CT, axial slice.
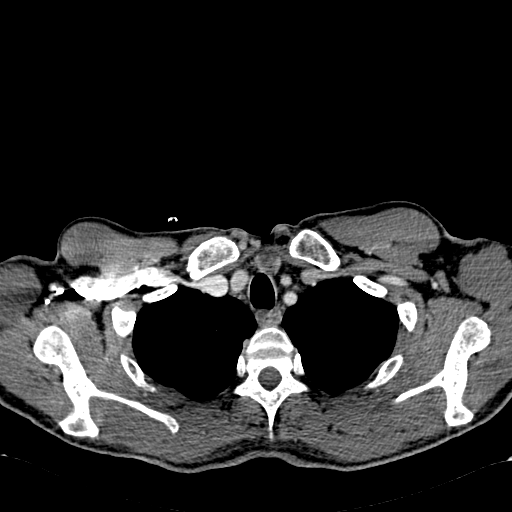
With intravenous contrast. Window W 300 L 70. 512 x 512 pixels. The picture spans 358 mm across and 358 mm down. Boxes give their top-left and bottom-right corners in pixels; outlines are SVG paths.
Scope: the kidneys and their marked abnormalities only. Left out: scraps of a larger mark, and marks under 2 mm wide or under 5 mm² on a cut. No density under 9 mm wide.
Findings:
This slice is roughly 24 cm above the level of the kidney and shows no kidney.